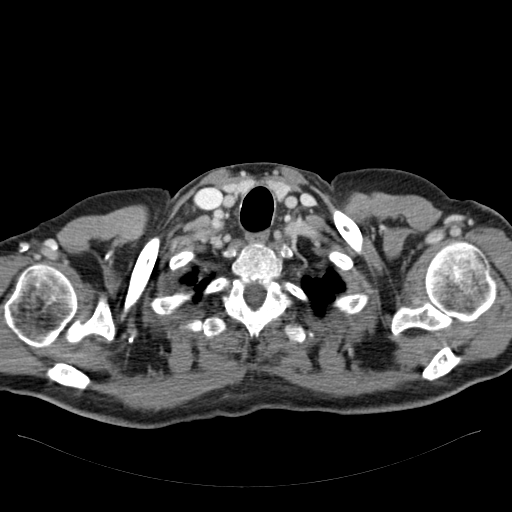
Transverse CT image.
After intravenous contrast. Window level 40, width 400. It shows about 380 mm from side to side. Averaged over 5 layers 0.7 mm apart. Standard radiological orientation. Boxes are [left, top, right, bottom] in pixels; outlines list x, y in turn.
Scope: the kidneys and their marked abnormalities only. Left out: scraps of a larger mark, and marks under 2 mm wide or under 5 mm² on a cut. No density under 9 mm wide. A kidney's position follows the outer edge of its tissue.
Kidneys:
No kidney is on this slice, which lies about 26 cm above the level of the kidneys.